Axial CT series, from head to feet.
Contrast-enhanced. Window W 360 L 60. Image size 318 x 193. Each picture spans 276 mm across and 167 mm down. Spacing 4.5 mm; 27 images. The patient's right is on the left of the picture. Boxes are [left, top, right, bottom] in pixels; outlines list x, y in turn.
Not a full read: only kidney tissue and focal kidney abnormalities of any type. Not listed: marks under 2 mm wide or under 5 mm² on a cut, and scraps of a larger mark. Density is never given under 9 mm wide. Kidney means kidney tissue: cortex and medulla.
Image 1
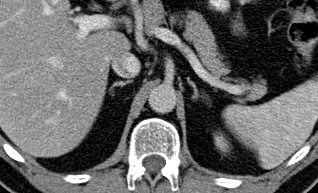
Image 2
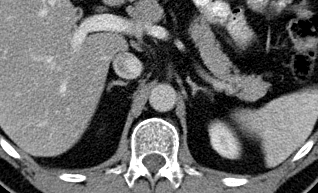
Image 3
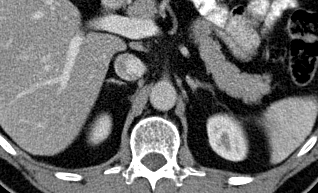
Left kidney: first seen on image 1. The right kidney comes into view on image 3. Image 1: left kidney [212, 133, 231, 153]. No abnormality is marked on images 1 to 3.
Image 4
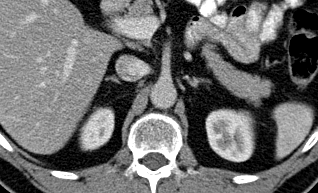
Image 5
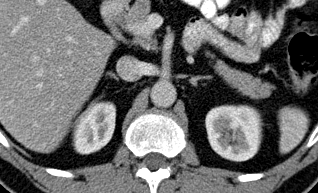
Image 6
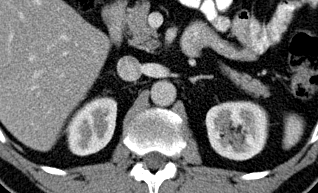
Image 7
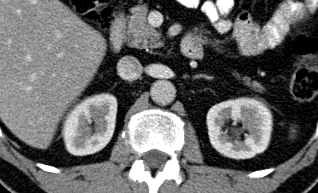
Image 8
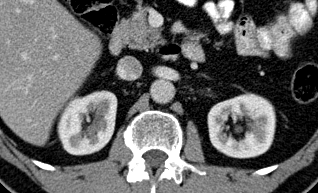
On image 7, right kidney [60, 91, 119, 158] and left kidney [205, 95, 275, 161]. No abnormality is marked on images 4 to 8.
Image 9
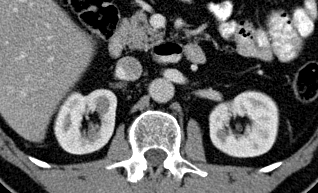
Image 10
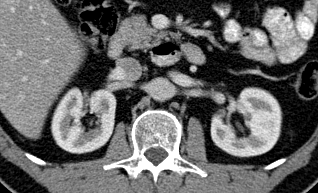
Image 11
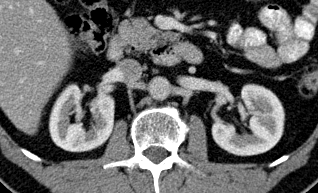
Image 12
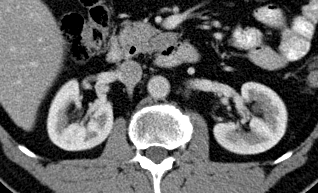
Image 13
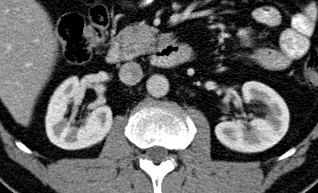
Image 13: right kidney [43, 74, 115, 152] and left kidney [214, 79, 291, 155]. Images 9 to 13: no abnormality recorded.
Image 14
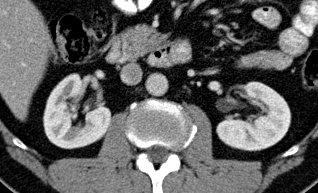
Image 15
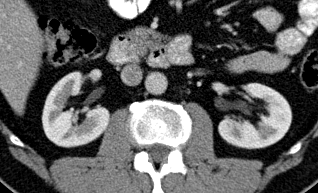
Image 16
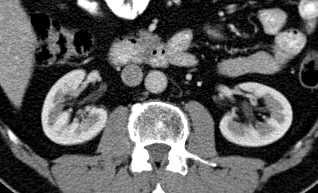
Image 16: right kidney [39, 67, 109, 146] and left kidney [218, 81, 294, 148]. No abnormality is marked on images 14 to 16.
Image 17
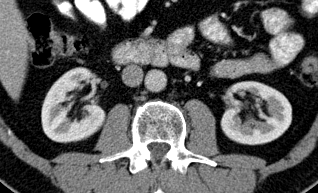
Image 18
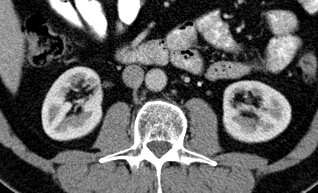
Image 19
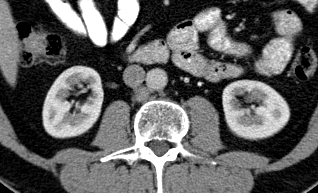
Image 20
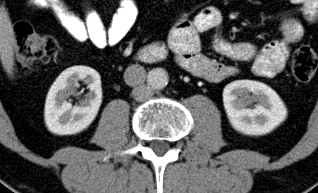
Image 17: right kidney [39, 65, 107, 145] and left kidney [219, 79, 294, 147]. No abnormality is marked on images 17 to 20.
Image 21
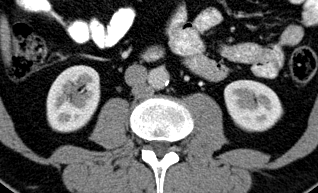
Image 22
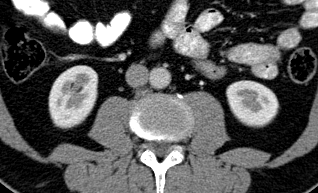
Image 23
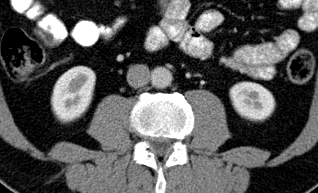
On image 23, right kidney [50, 64, 97, 125] and left kidney [228, 80, 277, 123]. Images 21 to 23: no abnormality recorded.
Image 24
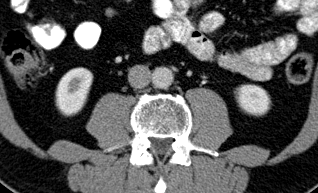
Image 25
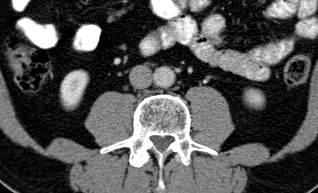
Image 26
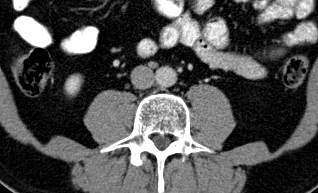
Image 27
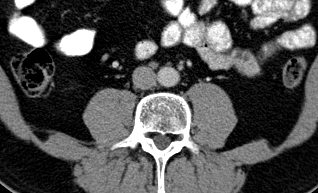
No abnormality is marked on images 24 to 27. The left kidney ends on image 25. Right kidney: last seen on image 26.
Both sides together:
Right kidney: about 12 cm long, about 180 mL of kidney tissue, no marked abnormalities.
Left kidney: about 12.5 cm long, about 190 mL of kidney tissue, no marked abnormalities.